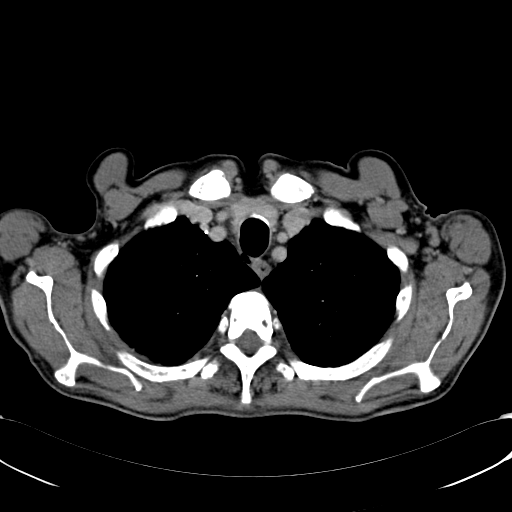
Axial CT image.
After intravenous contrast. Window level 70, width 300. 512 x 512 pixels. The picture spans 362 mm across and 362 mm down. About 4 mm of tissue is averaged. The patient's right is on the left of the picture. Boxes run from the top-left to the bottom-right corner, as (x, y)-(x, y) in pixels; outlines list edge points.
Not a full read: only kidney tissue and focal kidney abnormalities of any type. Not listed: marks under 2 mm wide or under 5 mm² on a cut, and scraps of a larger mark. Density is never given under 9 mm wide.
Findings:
This slice is about 25 cm above the level of the kidneys and shows no kidney.